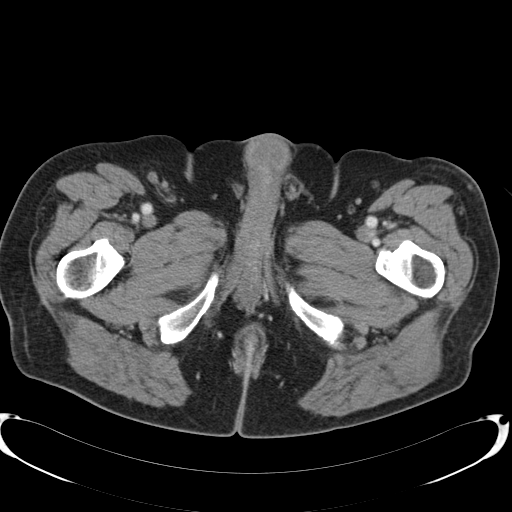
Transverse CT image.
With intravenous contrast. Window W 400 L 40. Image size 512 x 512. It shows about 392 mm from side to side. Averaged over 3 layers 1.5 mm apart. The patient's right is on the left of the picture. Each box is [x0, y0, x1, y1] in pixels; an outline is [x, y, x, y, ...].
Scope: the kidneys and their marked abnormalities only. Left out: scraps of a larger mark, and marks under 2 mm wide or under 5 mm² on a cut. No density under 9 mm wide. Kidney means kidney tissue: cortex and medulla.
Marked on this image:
No kidney is on this slice, which lies roughly 21 cm below the level of the kidneys.